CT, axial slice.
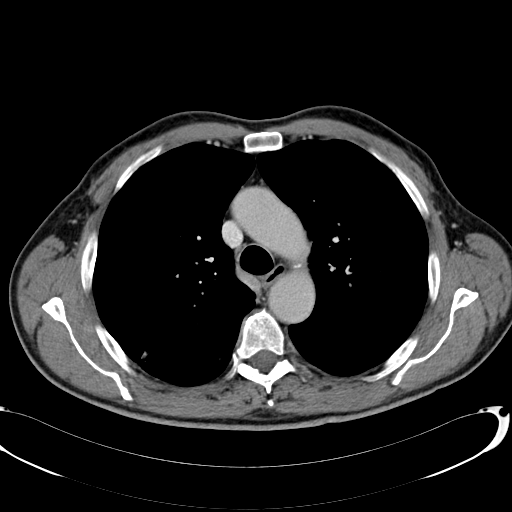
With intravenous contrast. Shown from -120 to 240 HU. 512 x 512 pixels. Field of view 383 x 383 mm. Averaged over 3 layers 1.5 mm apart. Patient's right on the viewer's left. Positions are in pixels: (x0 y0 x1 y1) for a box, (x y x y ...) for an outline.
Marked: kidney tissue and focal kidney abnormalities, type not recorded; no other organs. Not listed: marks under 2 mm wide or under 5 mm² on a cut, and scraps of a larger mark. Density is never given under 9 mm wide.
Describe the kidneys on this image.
The slice lies above the level of the kidneys, by about 21 cm; no kidney tissue is cut.